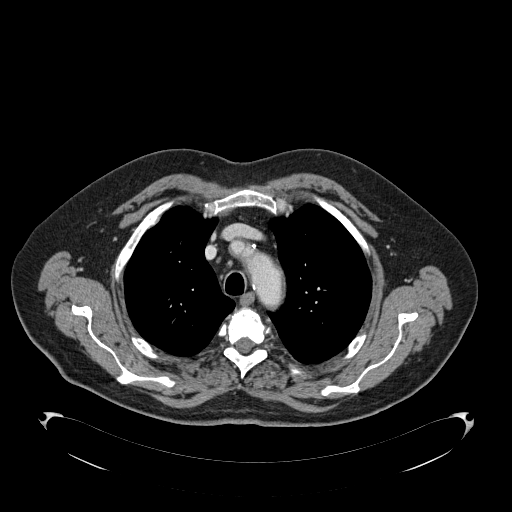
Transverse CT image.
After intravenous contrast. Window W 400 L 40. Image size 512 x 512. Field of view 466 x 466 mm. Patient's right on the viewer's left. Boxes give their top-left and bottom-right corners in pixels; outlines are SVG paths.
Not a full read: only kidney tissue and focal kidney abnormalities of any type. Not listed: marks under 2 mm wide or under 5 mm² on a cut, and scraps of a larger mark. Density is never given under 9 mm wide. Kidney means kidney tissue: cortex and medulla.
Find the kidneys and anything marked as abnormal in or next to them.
The slice lies above the level of the kidneys, by roughly 25 cm; no kidney tissue is cut.